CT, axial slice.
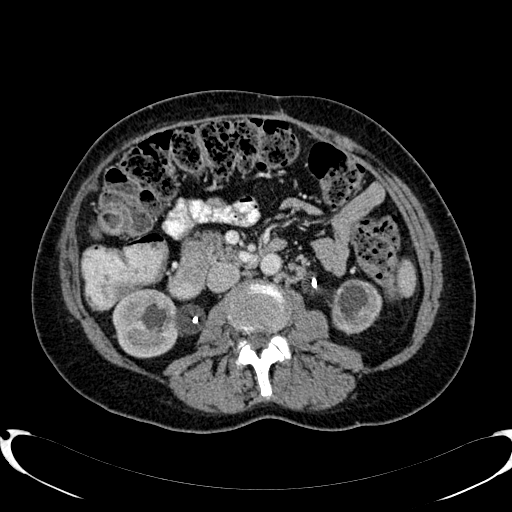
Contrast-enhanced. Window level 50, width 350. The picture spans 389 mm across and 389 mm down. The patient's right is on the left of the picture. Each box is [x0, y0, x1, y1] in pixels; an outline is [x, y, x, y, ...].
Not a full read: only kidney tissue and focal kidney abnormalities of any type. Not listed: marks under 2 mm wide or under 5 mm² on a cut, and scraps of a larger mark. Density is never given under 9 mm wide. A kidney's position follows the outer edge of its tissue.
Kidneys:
Right kidney [111, 289, 180, 359]. Left kidney tissue: [330, 278, 384, 335].
No lesion is recorded in either kidney on this cut.